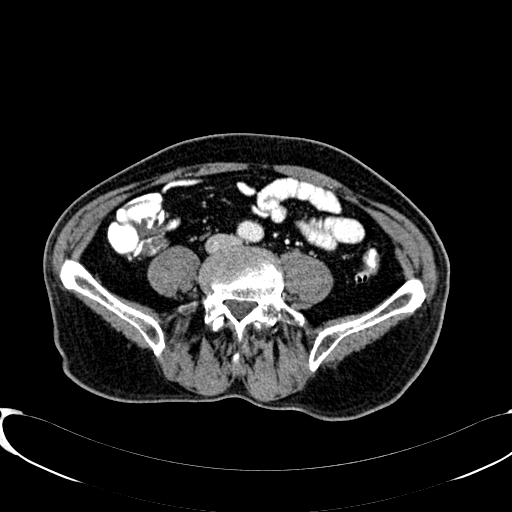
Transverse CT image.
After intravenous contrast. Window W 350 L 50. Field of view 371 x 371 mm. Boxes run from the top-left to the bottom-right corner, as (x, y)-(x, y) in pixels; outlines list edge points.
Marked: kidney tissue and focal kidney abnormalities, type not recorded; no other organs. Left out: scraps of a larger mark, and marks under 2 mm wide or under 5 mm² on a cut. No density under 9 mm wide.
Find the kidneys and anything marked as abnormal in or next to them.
This slice is about 5 cm below the level of the kidneys and shows no kidney.